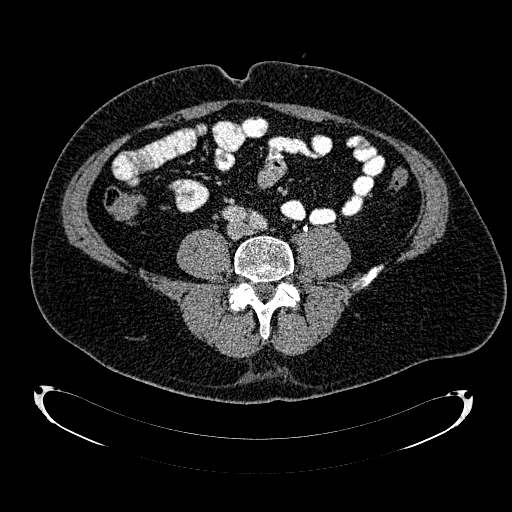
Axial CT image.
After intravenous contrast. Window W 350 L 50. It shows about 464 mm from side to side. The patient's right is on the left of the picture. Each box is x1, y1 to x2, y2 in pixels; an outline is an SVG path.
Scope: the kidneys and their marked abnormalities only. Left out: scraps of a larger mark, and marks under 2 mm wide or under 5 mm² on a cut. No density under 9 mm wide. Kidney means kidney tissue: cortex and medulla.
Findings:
The slice lies below the level of the kidneys, by about 3 cm; no kidney tissue is cut.